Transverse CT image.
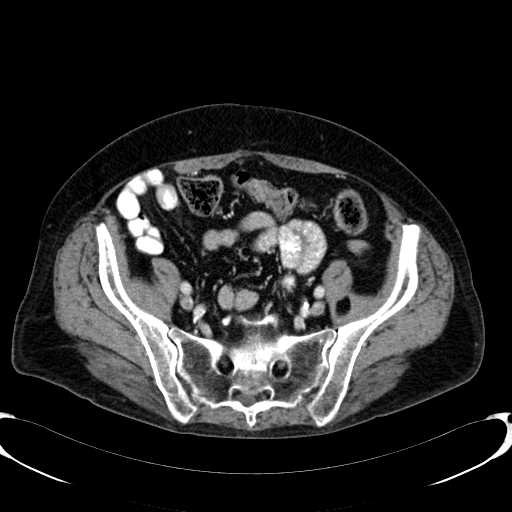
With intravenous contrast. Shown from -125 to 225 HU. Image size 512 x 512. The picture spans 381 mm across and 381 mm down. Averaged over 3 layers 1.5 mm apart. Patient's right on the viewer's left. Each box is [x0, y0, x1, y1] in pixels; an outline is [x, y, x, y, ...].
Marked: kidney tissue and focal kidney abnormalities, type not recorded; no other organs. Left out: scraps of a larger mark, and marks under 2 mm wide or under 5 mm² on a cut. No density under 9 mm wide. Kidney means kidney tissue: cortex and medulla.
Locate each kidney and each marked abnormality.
This slice is roughly 6 cm below the level of the kidney and shows no kidney.